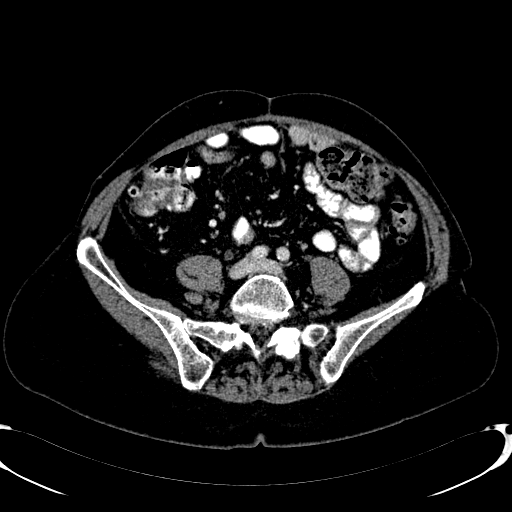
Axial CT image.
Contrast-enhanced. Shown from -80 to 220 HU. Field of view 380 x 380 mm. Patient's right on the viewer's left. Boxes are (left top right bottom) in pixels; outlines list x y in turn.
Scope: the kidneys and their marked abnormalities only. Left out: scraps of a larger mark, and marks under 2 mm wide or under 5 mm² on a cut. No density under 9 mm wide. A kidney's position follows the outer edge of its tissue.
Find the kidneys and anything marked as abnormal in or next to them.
No kidney is on this slice, which lies about 4 cm below the level of the kidneys.